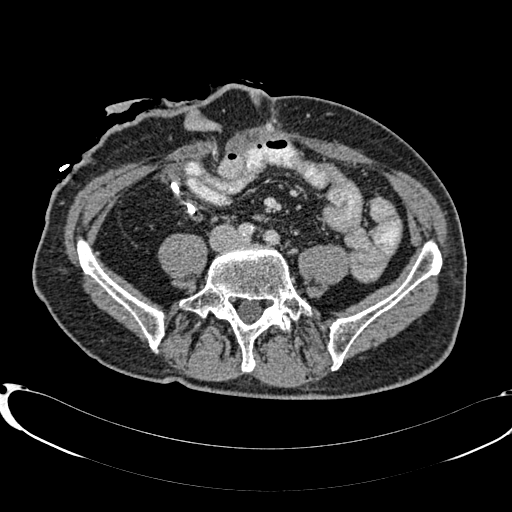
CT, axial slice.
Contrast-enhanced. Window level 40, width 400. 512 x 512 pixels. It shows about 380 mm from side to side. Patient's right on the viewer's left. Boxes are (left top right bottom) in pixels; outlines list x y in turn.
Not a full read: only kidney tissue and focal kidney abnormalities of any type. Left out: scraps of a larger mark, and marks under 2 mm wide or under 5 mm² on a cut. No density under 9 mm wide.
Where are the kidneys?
No kidney is on this slice, which lies less than 3 cm below the level of the kidney.
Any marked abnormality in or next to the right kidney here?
No.
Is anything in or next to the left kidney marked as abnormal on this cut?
No.